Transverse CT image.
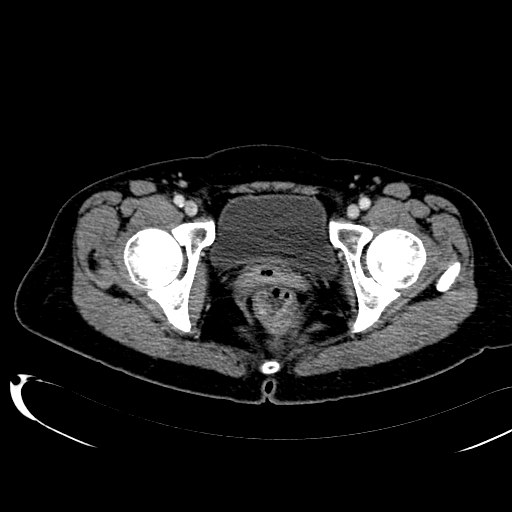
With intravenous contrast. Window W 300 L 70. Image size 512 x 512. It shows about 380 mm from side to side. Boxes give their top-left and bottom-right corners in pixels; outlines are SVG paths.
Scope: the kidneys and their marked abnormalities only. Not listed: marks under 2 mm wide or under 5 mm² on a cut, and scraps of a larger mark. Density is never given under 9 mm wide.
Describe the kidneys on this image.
No kidney is on this slice, which lies about 17 cm below the level of the kidneys.